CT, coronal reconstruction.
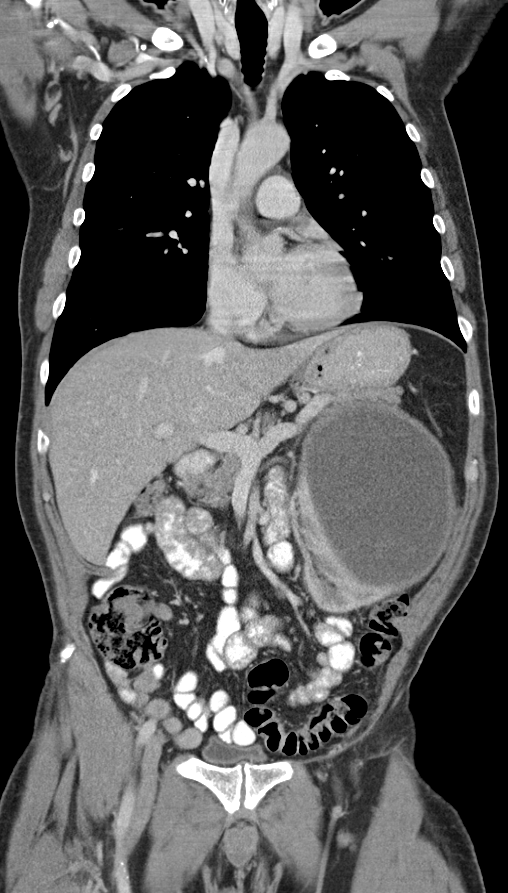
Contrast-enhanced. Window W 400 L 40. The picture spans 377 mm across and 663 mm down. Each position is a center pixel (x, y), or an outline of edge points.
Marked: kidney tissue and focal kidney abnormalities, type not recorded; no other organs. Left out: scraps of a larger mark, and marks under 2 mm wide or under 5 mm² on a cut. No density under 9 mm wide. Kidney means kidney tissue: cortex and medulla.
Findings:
No right kidney on this image. Left kidney tissue: outline (299, 458) (307, 472) (306, 488) (315, 509) (318, 520) (323, 529) (324, 541) (327, 547) (344, 566) (345, 572) (354, 580) (360, 582) (362, 586) (384, 589) (387, 594) (357, 608) (343, 612) (333, 612) (321, 609) (317, 606) (311, 597) (308, 591) (304, 560) (304, 524) (295, 505) (298, 493) (298, 488) (296, 484) (296, 472).
- Lesion of the left kidney, 148 mm, outline (342, 400) (375, 401) (398, 408) (402, 413) (424, 426) (431, 433) (439, 445) (450, 472) (451, 489) (454, 500) (450, 508) (452, 525) (449, 531) (448, 539) (444, 550) (436, 566) (420, 581) (411, 586) (396, 591) (384, 591) (383, 589) (379, 588) (361, 586) (358, 582) (352, 580) (344, 572) (343, 566) (328, 550) (324, 542) (323, 530) (318, 521) (315, 510) (306, 490) (307, 473) (300, 457) (303, 440) (317, 424) (321, 411) (328, 404); attenuation near 15 HU, darker than the nearby kidney tissue (about 95 HU).